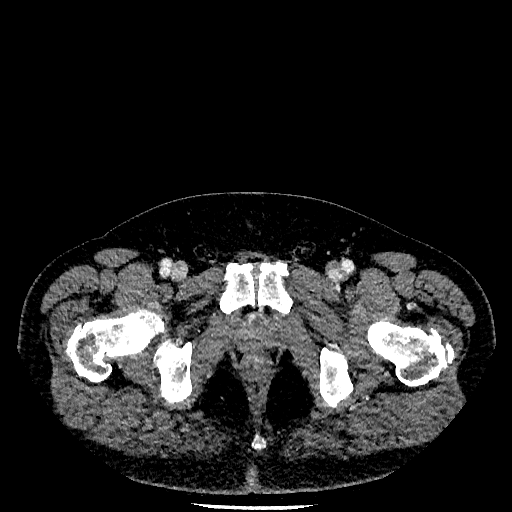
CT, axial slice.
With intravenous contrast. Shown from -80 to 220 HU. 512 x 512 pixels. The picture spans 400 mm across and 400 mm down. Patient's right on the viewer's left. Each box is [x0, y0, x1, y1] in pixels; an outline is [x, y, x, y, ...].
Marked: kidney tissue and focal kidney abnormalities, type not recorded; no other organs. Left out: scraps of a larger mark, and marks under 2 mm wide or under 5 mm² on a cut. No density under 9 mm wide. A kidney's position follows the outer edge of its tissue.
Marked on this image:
This slice is about 18 cm below the level of the kidney and shows no kidney.